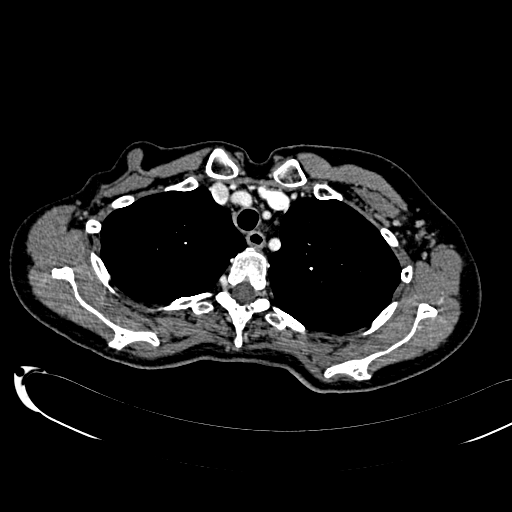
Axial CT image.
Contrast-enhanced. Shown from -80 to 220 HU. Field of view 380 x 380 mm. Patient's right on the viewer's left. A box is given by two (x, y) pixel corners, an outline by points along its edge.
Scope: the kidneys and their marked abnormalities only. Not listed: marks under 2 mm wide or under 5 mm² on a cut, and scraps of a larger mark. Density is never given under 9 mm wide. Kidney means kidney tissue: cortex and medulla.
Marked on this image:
The slice lies above the level of the kidneys, by about 20 cm; no kidney tissue is cut.